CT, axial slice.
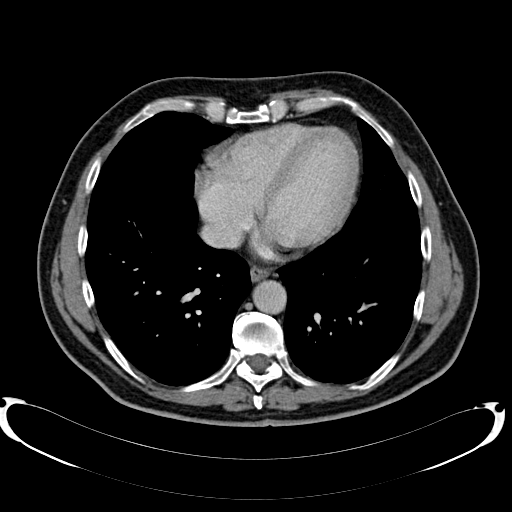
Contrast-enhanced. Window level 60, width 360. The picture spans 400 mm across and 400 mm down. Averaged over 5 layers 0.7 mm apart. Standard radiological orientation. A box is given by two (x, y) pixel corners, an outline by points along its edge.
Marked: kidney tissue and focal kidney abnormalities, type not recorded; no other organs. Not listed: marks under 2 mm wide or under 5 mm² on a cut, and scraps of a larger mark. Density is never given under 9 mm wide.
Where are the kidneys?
The slice lies above the level of the kidneys, by roughly 6 cm; no kidney tissue is cut.
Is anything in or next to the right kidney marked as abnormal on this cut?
No.
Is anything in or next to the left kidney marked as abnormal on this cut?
No.